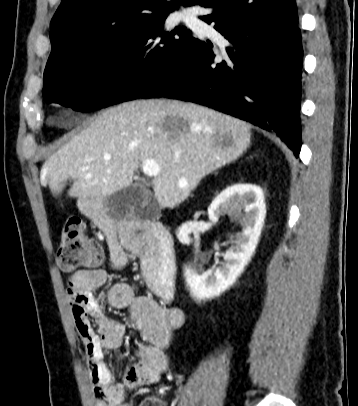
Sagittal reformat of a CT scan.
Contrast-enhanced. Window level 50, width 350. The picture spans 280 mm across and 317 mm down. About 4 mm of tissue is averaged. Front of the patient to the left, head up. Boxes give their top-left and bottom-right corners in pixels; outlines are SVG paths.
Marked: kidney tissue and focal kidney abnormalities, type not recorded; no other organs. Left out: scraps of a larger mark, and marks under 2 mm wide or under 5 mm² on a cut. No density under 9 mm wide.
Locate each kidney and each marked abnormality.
Right kidney tissue: x1=184 y1=180 x2=268 y2=302.
No focal lesion is recorded in the right kidney on this cut.